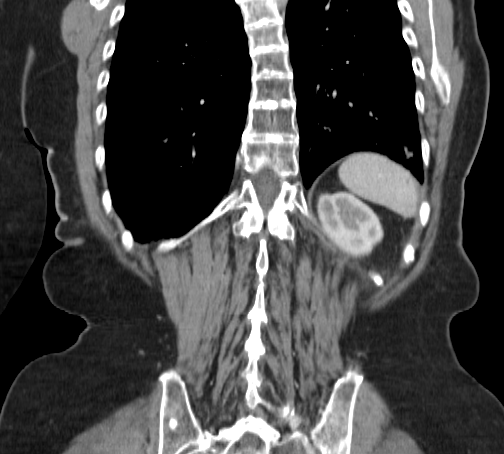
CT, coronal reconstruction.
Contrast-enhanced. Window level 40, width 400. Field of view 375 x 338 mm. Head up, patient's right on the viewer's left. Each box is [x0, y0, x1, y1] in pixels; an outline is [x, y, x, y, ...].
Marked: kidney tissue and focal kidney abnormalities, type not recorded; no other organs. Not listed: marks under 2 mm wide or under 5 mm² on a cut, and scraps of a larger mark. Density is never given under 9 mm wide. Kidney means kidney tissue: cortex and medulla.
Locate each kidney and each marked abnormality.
The right kidney is not seen on this cut. Left kidney [316, 189, 385, 257].